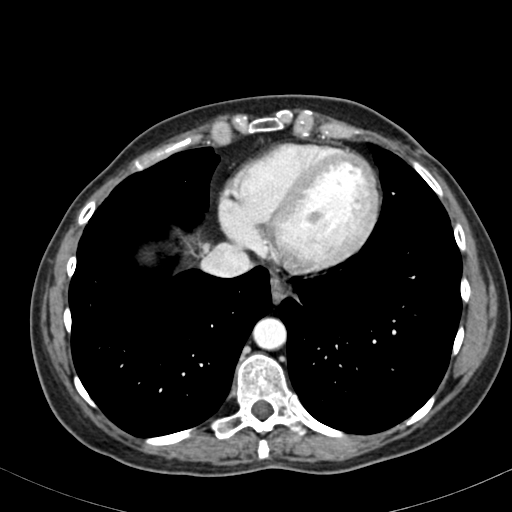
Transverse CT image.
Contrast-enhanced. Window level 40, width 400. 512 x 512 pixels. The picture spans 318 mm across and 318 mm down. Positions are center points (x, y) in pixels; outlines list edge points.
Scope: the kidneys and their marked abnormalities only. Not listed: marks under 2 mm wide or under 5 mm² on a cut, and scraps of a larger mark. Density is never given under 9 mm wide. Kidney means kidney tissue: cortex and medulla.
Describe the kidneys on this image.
This slice is roughly 6 cm above the level of the kidneys and shows no kidney.